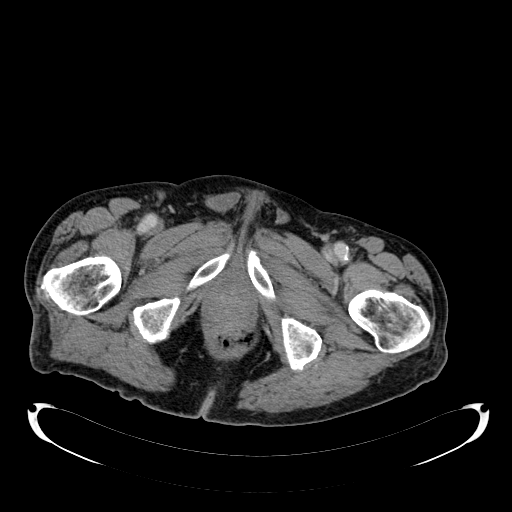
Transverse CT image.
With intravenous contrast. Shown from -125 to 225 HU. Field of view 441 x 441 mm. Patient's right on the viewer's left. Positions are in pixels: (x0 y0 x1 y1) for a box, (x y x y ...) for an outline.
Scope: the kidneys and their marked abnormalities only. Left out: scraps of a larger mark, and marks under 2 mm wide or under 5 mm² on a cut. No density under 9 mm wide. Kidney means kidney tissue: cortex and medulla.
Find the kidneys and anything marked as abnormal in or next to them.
This slice is about 17 cm below the level of the kidneys and shows no kidney.